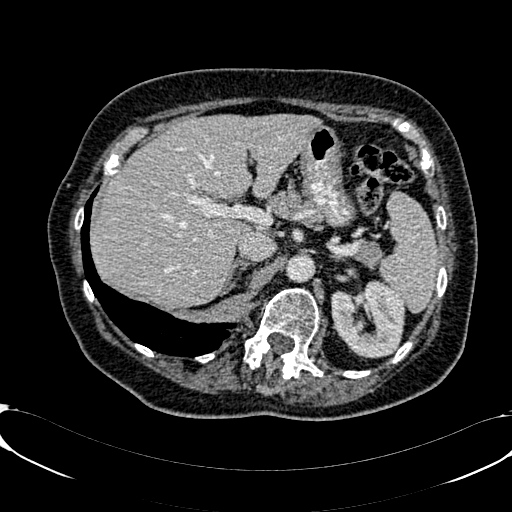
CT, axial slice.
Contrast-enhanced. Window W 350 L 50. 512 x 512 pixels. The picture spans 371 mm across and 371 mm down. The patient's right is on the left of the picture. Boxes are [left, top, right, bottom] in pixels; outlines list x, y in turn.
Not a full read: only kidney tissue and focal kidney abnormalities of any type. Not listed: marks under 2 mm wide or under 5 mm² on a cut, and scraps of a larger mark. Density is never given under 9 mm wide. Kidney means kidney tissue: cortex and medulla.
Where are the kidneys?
No right kidney on this image. The left renal parenchyma is at [329, 279, 407, 360].
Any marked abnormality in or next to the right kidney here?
No.
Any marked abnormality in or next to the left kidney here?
No. The left kidney shows no marked focal lesion here.